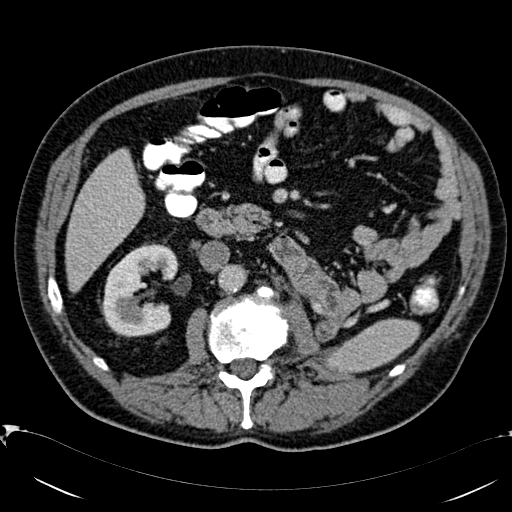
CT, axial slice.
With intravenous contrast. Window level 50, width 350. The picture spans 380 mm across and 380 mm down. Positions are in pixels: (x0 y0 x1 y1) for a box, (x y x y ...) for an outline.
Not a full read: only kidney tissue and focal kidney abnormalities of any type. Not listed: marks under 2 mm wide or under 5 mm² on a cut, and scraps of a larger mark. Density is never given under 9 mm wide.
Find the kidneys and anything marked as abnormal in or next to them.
The right renal parenchyma is at (101 243 180 339). The left renal fossa holds no kidney.
The right kidney shows no marked lesion here.